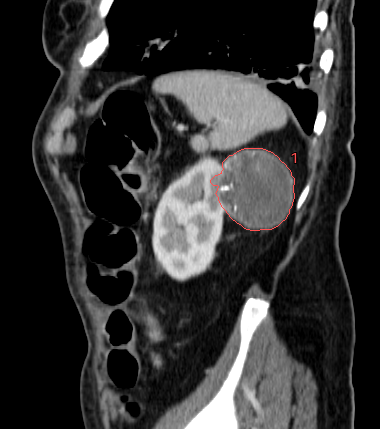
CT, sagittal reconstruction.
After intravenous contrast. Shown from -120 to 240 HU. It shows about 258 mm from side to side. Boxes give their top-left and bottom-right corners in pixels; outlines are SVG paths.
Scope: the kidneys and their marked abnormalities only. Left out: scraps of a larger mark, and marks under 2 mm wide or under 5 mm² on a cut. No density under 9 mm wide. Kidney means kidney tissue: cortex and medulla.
Left kidney tissue: outline M205 159L216 160L220 164H223L225 167L223 171L224 174L217 177L212 181V182L220 185V189L217 193L220 197L222 204L228 212L224 219L221 238L215 250V256L210 266L201 274L187 279L185 281H177L171 278L165 272L156 258L152 243L154 217L158 204L171 184L198 162Z.
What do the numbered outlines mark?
1. 56 by 50 mm focal abnormality of the left kidney, posterior part, mean about 40 HU, hypodense to the adjacent parenchyma (125 HU).